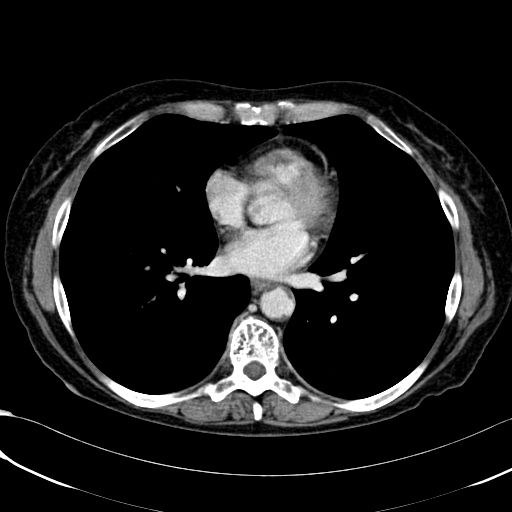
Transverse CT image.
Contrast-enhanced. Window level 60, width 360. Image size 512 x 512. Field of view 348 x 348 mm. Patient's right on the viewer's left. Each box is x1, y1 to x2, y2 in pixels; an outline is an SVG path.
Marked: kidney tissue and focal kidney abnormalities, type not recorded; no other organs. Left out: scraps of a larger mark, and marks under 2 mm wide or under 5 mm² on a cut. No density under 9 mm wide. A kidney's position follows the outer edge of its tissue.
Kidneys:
The slice lies above the level of the kidneys, by about 11 cm; no kidney tissue is cut.